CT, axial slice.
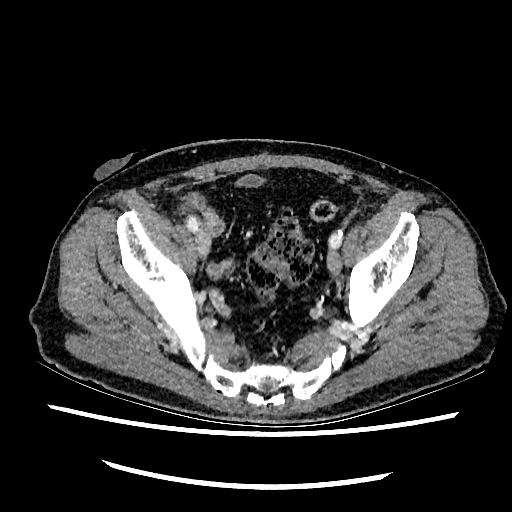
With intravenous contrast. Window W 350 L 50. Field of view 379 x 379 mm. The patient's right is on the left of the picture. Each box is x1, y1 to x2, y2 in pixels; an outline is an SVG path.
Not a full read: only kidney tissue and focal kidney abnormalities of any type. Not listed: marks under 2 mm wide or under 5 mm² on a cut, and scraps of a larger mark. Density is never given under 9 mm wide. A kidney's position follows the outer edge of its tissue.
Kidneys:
No kidney is on this slice, which lies about 13 cm below the level of the kidneys.